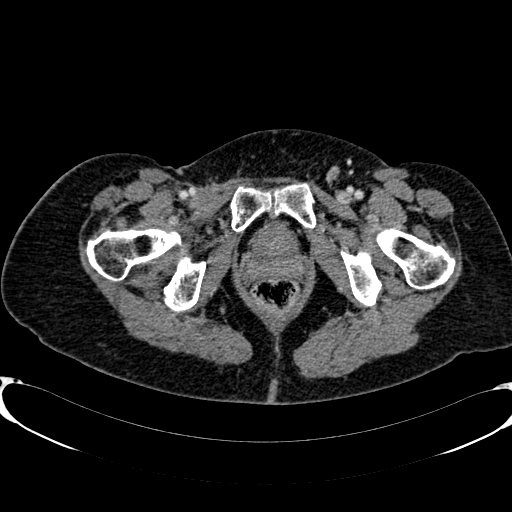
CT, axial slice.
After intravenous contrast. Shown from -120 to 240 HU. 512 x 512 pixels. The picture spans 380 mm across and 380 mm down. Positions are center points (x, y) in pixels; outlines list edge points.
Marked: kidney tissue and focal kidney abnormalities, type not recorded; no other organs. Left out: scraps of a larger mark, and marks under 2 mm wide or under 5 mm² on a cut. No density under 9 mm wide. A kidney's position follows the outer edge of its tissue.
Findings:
The slice lies below the level of the kidneys, by about 18 cm; no kidney tissue is cut.